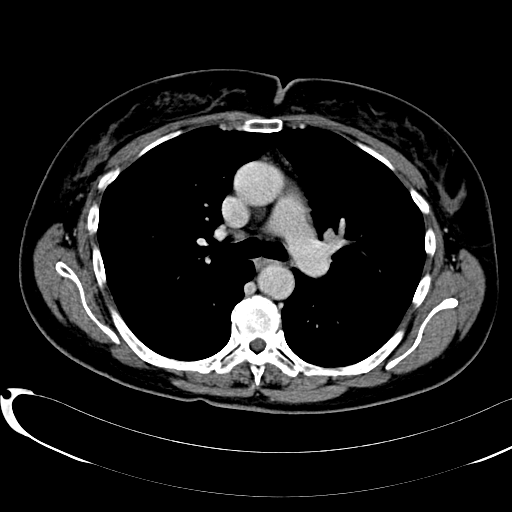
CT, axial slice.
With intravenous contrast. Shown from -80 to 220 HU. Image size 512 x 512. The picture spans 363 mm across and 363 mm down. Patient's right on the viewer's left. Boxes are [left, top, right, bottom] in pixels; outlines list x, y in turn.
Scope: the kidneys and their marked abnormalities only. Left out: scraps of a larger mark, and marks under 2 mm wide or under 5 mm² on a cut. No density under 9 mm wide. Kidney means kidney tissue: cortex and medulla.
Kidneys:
The slice lies above the level of the kidneys, by roughly 16 cm; no kidney tissue is cut.